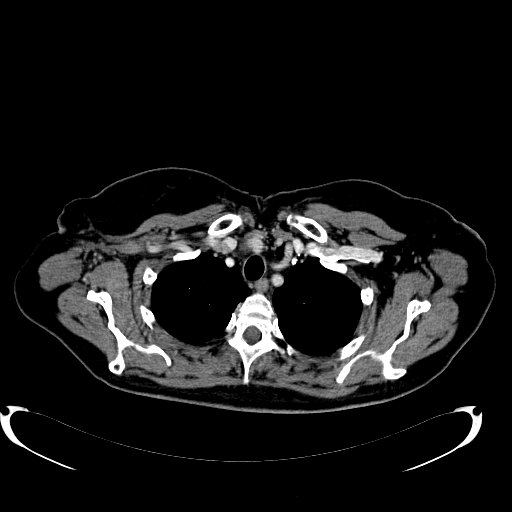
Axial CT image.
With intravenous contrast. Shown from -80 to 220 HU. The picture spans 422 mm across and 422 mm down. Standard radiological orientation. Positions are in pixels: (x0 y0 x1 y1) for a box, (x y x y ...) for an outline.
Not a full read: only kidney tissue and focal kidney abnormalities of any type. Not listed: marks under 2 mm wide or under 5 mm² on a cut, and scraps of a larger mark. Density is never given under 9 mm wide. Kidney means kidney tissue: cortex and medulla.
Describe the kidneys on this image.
This slice is roughly 20 cm above the level of the kidneys and shows no kidney.